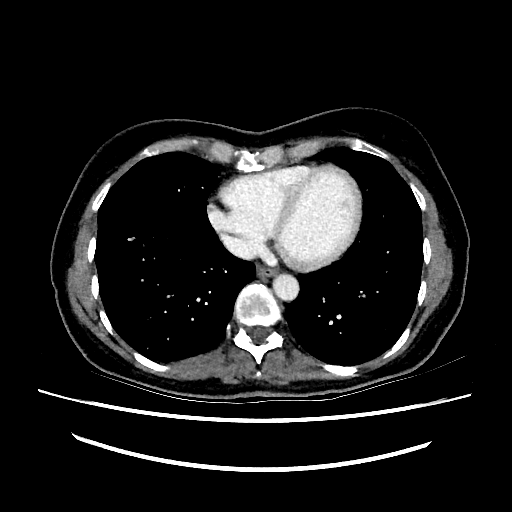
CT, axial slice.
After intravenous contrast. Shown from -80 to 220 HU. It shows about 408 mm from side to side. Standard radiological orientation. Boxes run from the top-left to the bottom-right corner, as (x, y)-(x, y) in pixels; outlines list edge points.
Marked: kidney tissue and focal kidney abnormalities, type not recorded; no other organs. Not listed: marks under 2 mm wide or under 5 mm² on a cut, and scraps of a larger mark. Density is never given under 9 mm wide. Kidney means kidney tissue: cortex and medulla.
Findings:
The slice lies above the level of the kidneys, by about 6 cm; no kidney tissue is cut.